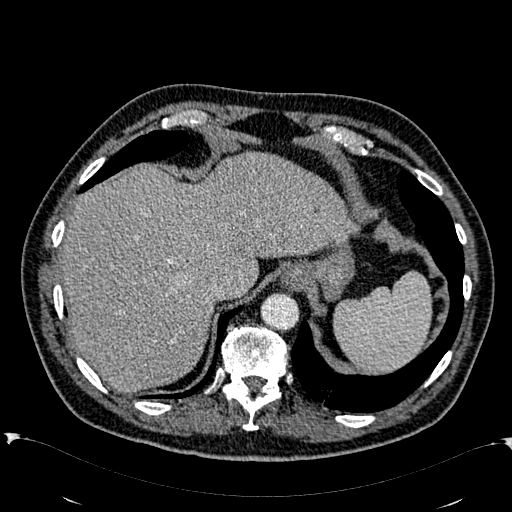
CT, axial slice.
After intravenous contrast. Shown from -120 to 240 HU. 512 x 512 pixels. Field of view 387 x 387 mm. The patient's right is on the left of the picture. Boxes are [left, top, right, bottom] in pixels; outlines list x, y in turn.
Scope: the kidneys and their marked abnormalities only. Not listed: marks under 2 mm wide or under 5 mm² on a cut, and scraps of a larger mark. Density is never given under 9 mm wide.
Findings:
The slice lies above the level of the kidneys, by less than 3 cm; no kidney tissue is cut.